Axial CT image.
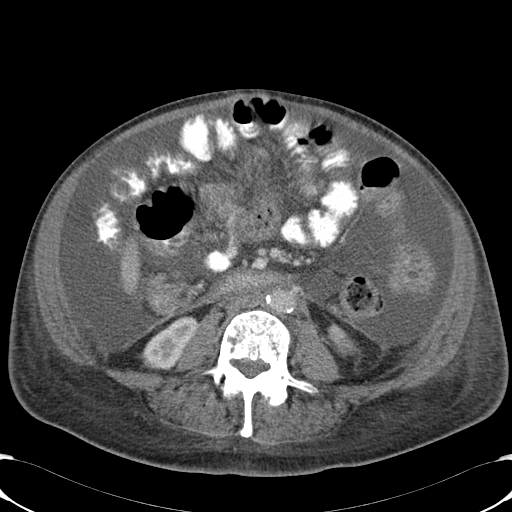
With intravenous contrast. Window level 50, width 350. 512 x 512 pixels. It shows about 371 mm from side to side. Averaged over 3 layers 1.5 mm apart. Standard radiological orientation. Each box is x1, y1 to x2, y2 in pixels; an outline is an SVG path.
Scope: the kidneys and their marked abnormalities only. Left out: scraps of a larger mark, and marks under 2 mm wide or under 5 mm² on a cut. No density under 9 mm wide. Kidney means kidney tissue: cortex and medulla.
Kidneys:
Right kidney tissue: outline M182 317H193L194 319H196L197 328L195 335L190 340L189 344L185 347L178 362L175 364V366L169 368L168 370H164L163 368L149 367L145 362L144 352L146 345L149 343L150 339L155 337L161 331L165 330L168 326L176 322L177 320L181 319Z, at the level of its lower pole. Left kidney tissue: outline M334 328L341 329L348 335L353 345L352 350L345 352L337 347L331 336L332 330Z, at the level of its lower pole.
No focal abnormality is marked in either kidney on this image.